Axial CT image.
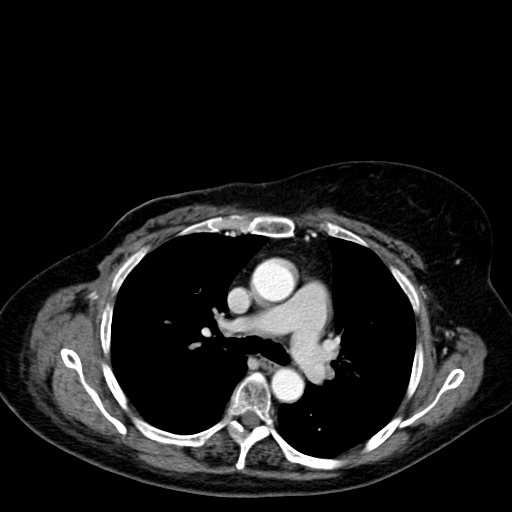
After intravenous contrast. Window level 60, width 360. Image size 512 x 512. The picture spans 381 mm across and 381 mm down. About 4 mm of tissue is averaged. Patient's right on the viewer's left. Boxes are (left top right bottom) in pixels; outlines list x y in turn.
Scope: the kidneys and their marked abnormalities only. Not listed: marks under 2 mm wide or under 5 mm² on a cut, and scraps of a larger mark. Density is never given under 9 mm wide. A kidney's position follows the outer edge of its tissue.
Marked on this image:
No kidney is on this slice, which lies about 13 cm above the level of the kidneys.